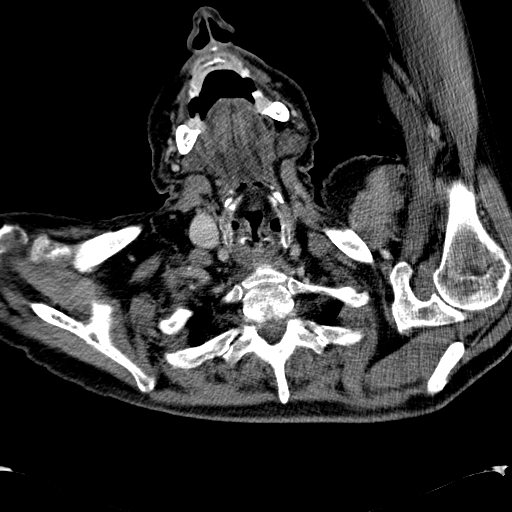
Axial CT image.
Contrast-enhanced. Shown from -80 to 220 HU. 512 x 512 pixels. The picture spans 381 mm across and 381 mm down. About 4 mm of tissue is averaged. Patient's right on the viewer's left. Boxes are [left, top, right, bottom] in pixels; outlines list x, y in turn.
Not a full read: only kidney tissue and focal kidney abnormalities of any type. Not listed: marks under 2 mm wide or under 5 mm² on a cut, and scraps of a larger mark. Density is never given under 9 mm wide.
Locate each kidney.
The slice lies above the level of the kidneys, by roughly 26 cm; no kidney tissue is cut.
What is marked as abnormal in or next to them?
None.